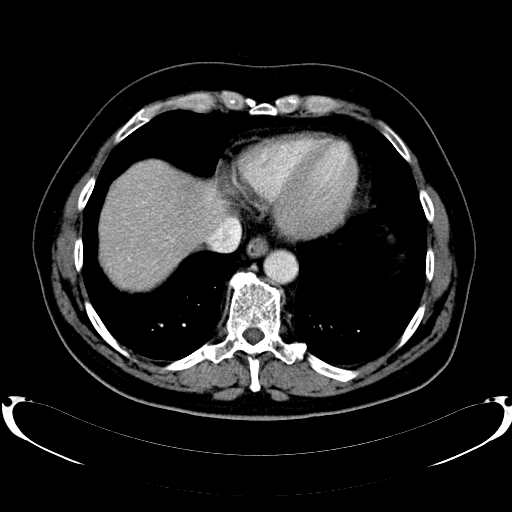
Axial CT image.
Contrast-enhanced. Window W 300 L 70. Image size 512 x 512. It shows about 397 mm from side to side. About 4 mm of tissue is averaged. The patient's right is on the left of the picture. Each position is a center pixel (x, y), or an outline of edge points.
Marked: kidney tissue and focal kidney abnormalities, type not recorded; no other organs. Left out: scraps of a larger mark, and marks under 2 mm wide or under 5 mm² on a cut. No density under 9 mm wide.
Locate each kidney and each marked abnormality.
No kidney is on this slice, which lies roughly 8 cm above the level of the kidneys.